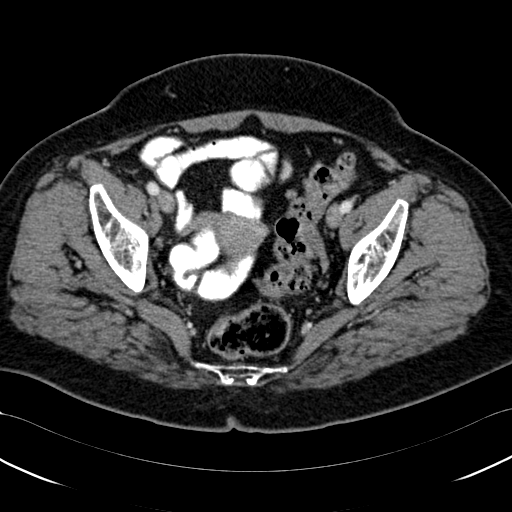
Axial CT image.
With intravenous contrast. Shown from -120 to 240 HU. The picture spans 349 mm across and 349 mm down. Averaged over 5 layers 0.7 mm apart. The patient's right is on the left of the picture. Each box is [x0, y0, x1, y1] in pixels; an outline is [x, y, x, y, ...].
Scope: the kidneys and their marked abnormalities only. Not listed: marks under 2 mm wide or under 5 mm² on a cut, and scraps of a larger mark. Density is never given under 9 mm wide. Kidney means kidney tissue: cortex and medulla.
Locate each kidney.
This slice is about 12 cm below the level of the kidneys and shows no kidney.
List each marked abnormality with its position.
None.